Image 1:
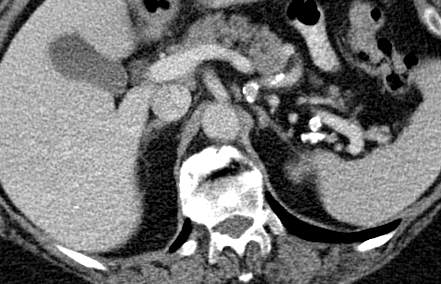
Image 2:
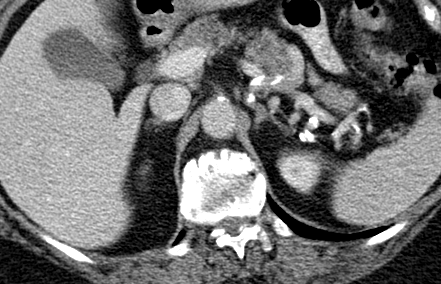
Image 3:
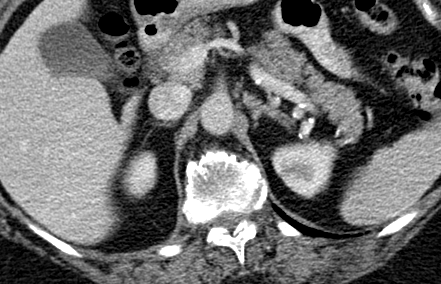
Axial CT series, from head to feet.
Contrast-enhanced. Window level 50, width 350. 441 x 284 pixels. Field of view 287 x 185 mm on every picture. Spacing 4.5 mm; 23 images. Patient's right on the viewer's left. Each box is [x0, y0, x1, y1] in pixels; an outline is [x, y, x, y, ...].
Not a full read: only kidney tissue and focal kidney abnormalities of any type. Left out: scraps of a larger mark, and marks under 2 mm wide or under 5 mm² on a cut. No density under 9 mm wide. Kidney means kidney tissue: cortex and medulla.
The left kidney comes into view on image 1. Right kidney: first seen on image 3. Image 2: left kidney [277, 152, 321, 194]. The left kidney shows an abnormality that goes on past image 3.
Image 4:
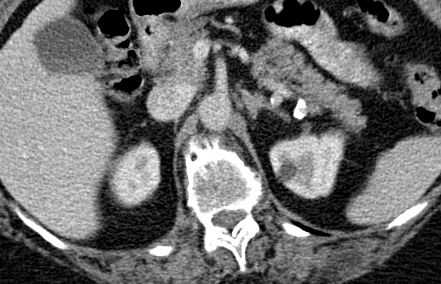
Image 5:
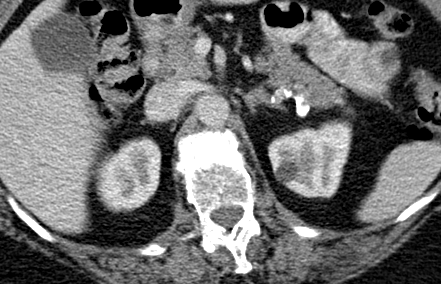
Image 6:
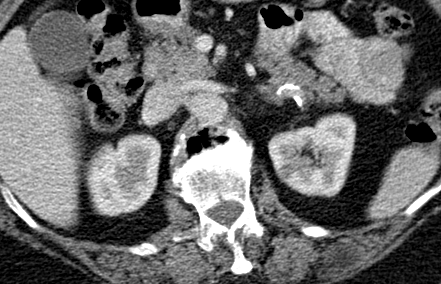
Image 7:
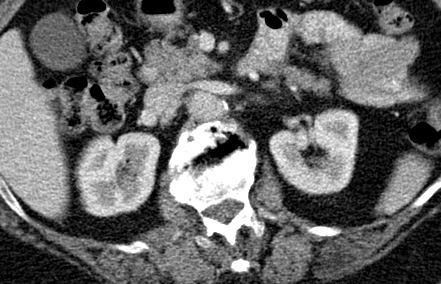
On image 4, right kidney [108, 142, 162, 206] and left kidney outline [332, 132, 339, 132, 342, 135, 342, 137, 344, 138, 344, 147, 342, 148, 342, 160, 339, 162, 338, 171, 336, 172, 335, 183, 333, 184, 329, 194, 320, 195, 316, 198, 306, 198, 301, 197, 300, 195, 290, 191, 286, 184, 296, 175, 297, 168, 289, 160, 286, 160, 278, 171, 273, 171, 272, 162, 270, 161, 270, 151, 272, 150, 272, 147, 275, 144, 280, 143, 281, 141, 294, 140, 295, 138, 299, 137, 321, 138, 324, 135, 331, 134]. The left kidney has an abnormality of 17 by 13 mm, medial upper pole, on images 3 to 6, widest on image 5 at [274, 159, 298, 185]; average density 10 HU, close to water in density.
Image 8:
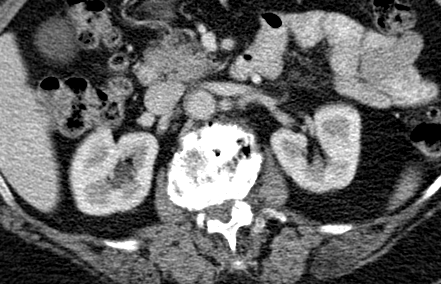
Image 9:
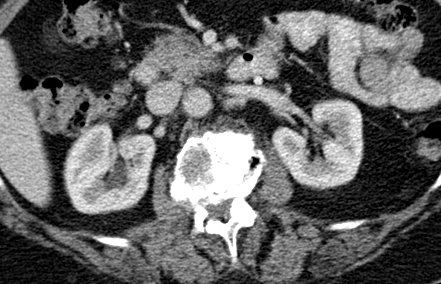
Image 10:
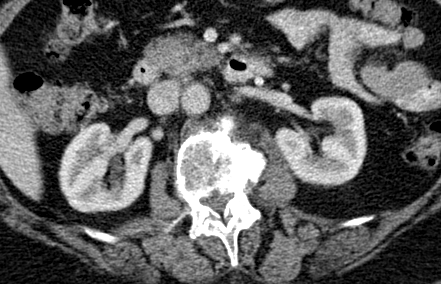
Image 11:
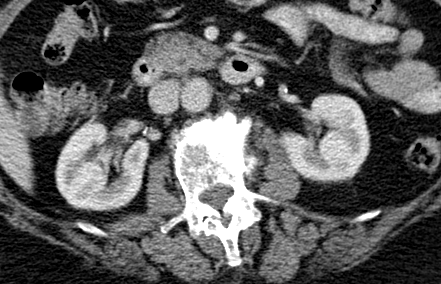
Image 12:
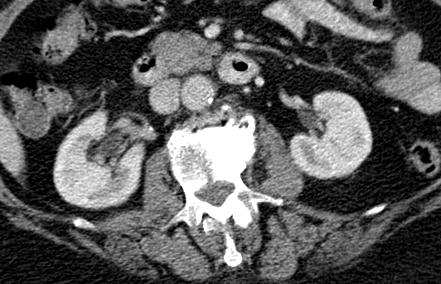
On image 9, right kidney [62, 122, 157, 216] and left kidney [271, 98, 366, 191]. Images 8 to 12: no abnormality recorded.
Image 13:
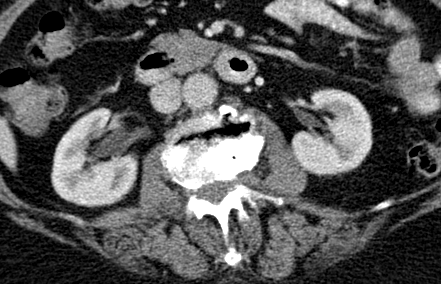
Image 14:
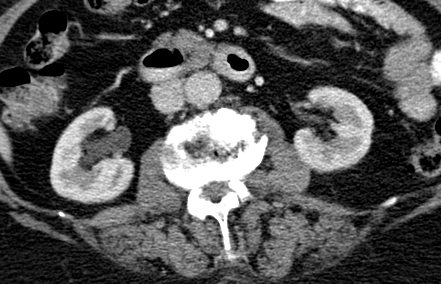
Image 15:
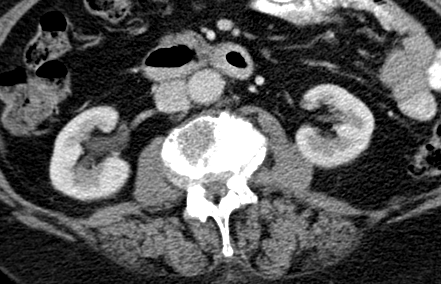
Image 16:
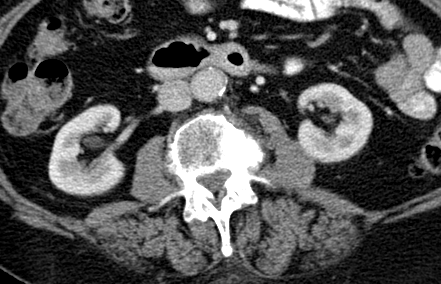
Image 16: right kidney [46, 104, 126, 197] and left kidney [296, 81, 375, 165]. No abnormality is marked on images 13 to 16.
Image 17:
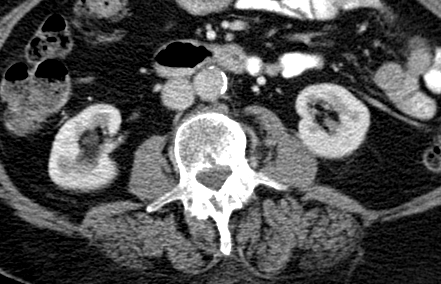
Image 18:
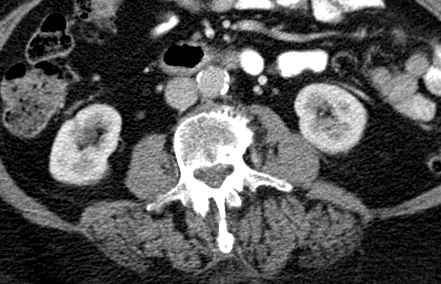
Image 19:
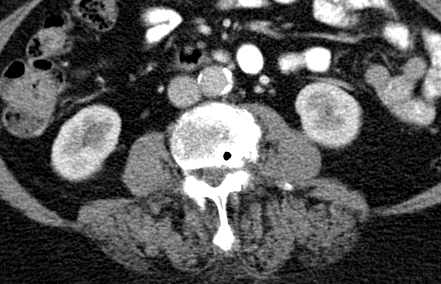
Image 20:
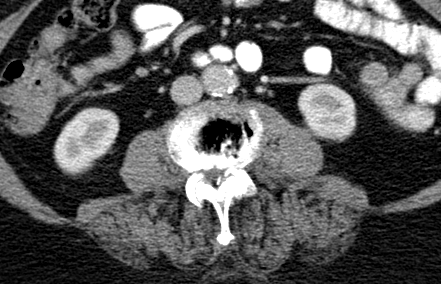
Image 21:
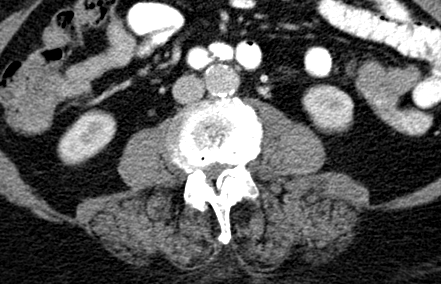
Image 18: right kidney [47, 102, 124, 186] and left kidney [292, 81, 369, 156]. No abnormality is marked on images 17 to 21.
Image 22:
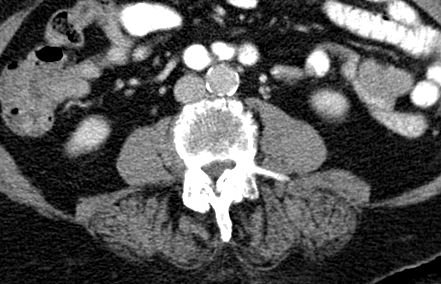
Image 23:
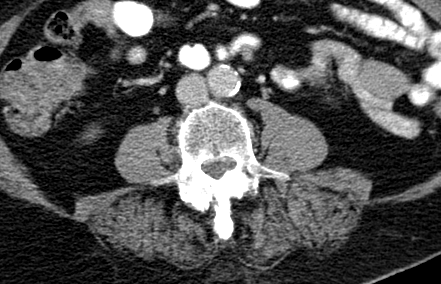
Image 22: right kidney [65, 113, 112, 157] and left kidney [308, 87, 351, 122]. Images 22 to 23: no abnormality recorded. Left kidney: last seen on image 22. Right kidney: last seen on image 22.
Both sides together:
Right kidney: about 10.5 cm long, about 150 mL of kidney tissue, no marked abnormalities.
Left kidney: about 11.5 cm long, about 150 mL of kidney tissue, one marked abnormality.